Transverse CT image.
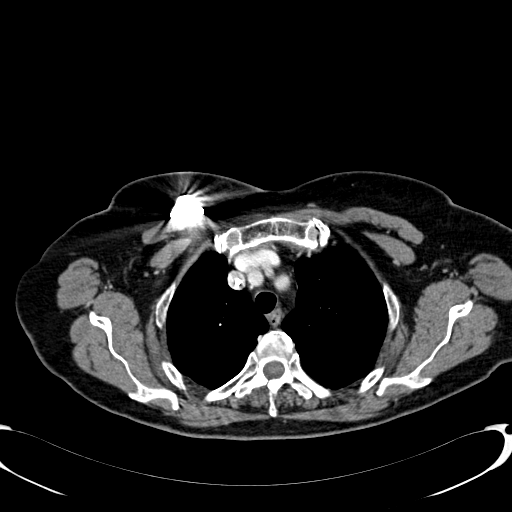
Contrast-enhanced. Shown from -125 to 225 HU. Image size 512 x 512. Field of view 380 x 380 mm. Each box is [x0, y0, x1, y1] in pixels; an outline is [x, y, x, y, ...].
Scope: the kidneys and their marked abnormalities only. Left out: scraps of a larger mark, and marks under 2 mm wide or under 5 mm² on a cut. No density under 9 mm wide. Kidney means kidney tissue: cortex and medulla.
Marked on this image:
This slice is roughly 21 cm above the level of the kidneys and shows no kidney.